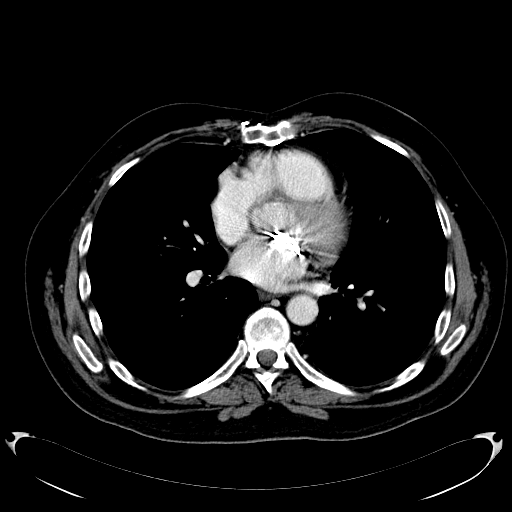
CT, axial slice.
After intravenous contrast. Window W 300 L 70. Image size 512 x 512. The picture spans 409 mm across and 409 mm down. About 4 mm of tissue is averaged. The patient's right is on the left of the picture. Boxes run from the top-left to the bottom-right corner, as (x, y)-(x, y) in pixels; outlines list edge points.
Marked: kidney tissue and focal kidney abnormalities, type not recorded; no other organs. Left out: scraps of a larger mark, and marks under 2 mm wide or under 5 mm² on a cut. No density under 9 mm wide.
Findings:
The slice lies above the level of the kidneys, by roughly 9 cm; no kidney tissue is cut.